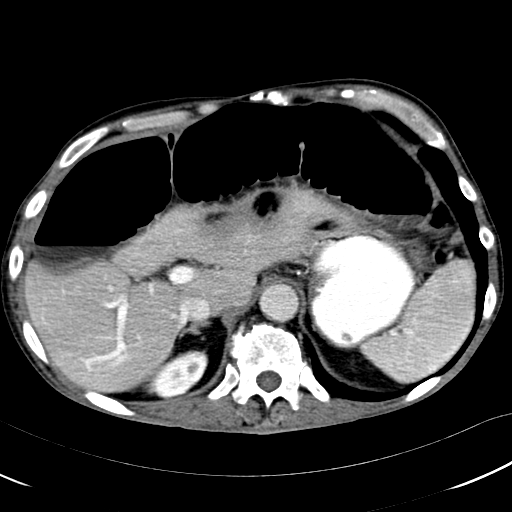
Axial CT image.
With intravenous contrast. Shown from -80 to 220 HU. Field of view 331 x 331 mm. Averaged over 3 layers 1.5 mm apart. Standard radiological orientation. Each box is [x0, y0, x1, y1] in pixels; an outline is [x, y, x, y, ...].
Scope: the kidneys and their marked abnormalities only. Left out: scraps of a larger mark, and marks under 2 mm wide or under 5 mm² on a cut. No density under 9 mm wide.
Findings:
Right kidney tissue: outline [189, 353, 202, 353, 206, 357, 206, 367, 199, 380, 188, 390, 176, 396, 167, 397, 159, 393, 155, 388, 155, 380, 157, 376, 166, 365], at the level of its upper pole. This cut lies at the very end of the left kidney.
The right kidney shows no marked abnormality here.